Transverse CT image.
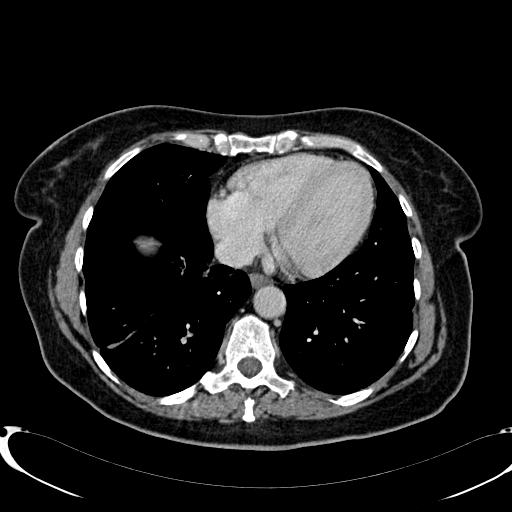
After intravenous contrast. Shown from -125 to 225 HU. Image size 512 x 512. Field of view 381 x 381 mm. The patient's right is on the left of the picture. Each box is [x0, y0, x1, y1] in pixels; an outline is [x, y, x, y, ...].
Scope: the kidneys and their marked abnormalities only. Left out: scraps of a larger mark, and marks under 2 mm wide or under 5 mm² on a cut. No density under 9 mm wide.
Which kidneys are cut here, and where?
This slice is about 7 cm above the level of the kidneys and shows no kidney.
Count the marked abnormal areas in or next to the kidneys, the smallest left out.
None.